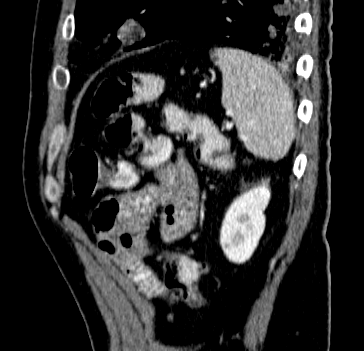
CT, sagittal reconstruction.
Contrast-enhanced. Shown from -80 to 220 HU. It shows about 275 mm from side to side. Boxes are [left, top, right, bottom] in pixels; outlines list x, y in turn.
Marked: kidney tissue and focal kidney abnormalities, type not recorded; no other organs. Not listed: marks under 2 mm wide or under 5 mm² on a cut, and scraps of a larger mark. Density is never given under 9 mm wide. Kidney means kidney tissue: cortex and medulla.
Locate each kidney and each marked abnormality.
The left renal parenchyma is at [219, 181, 272, 266].
The left kidney shows no marked focal lesion here.